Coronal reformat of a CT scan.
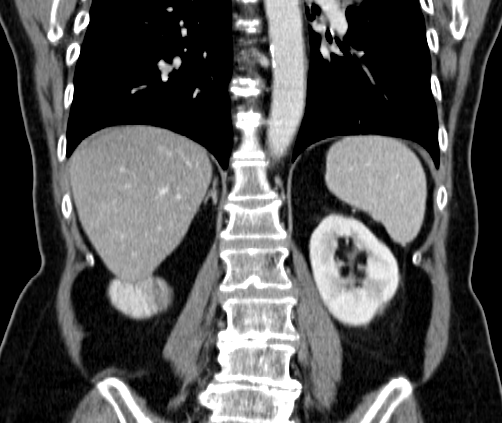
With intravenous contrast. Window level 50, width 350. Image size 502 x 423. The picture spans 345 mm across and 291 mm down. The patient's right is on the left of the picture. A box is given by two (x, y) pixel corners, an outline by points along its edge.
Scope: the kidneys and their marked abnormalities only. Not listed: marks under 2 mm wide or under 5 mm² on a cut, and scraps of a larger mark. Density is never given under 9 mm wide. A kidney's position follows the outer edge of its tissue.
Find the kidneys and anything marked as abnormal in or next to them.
The right kidney is not seen on this cut. Left kidney tissue: outline (332, 215) (351, 218) (360, 223) (363, 223) (375, 234) (383, 244) (390, 249) (397, 262) (400, 279) (392, 298) (365, 325) (354, 326) (342, 322) (338, 319) (322, 301) (313, 279) (313, 270) (310, 258) (311, 234) (323, 220).